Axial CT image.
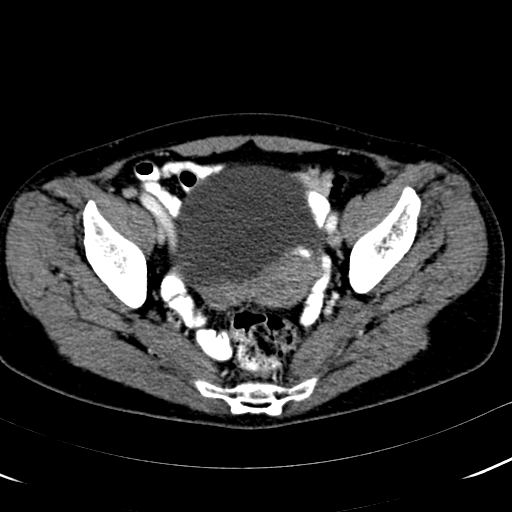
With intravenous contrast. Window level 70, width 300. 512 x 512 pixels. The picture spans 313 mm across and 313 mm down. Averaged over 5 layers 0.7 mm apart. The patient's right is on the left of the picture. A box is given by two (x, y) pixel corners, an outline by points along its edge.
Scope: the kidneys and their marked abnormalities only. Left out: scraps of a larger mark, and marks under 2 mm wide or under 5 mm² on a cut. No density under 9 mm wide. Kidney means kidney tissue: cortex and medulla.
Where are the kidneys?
No kidney is on this slice, which lies about 13 cm below the level of the kidneys.
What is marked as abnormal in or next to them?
None.